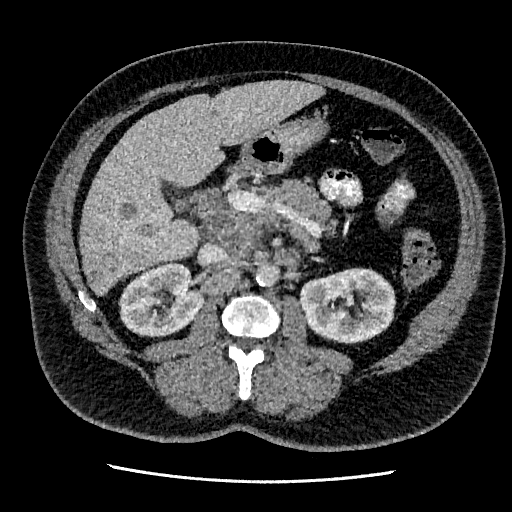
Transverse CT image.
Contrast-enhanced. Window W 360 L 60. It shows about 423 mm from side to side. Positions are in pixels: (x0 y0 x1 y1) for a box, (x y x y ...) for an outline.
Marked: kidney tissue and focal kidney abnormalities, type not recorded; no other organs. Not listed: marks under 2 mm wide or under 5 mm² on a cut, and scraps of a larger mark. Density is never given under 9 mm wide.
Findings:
Right kidney tissue: (118 262 204 339), cut through its middle third. The left renal parenchyma is at (299 267 398 346).
No focal abnormality is marked in the right kidney on this image.